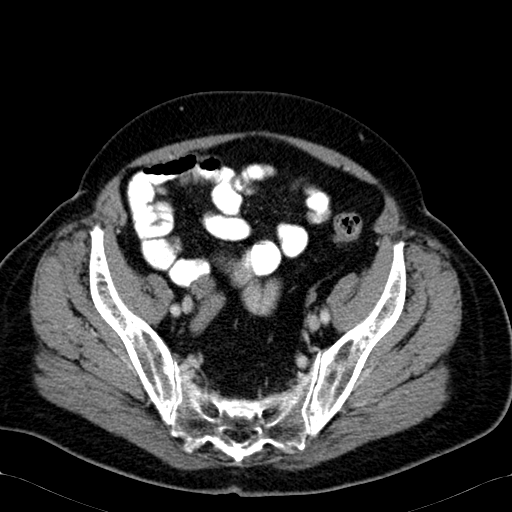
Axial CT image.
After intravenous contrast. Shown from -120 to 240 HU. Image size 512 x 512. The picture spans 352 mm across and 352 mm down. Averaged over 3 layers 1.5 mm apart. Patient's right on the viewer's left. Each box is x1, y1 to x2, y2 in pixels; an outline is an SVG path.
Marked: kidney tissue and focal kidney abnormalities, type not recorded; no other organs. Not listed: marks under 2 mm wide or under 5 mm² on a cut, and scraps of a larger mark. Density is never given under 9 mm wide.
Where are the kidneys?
The slice lies below the level of the kidney, by roughly 10 cm; no kidney tissue is cut.
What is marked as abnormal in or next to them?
None.